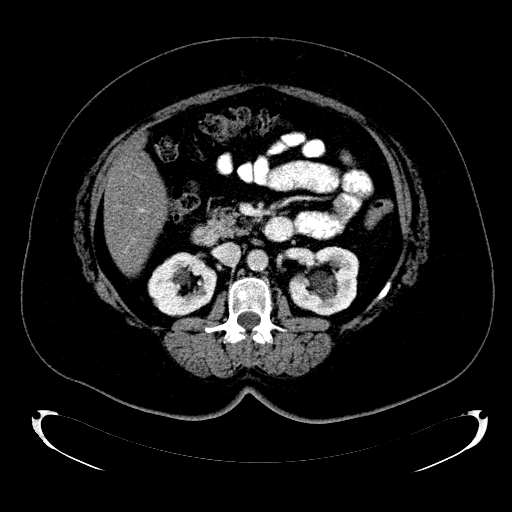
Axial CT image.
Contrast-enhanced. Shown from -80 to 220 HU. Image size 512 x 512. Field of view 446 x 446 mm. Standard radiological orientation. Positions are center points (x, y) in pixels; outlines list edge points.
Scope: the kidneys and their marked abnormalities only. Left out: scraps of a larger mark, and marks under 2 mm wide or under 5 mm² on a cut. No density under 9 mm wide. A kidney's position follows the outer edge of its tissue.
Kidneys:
Right kidney tissue: outline (180, 252) (188, 253) (189, 255) (201, 259) (210, 269) (214, 271) (217, 277) (216, 288) (211, 300) (199, 309) (191, 313) (188, 313) (187, 315) (168, 315) (158, 309) (154, 298) (150, 296) (149, 281) (152, 278) (158, 266) (160, 266) (168, 259). Left kidney tissue: outline (327, 247) (339, 247) (349, 250) (351, 253) (354, 254) (358, 259) (358, 273) (357, 289) (354, 301) (347, 309) (326, 316) (319, 315) (314, 311) (298, 307) (293, 300) (292, 294) (290, 293) (290, 281) (297, 274) (302, 274) (305, 278) (307, 289) (311, 294) (320, 297) (328, 297) (330, 295) (335, 295) (338, 292) (338, 281) (336, 280) (336, 272) (339, 269) (337, 267) (334, 267) (328, 262) (320, 264) (315, 255) (319, 250), at the level of its mid portion.
Lesion of the right kidney, medial part, 5 by 5 mm, at center (203, 292). Marked area at the sinus of the left kidney, at center (322, 284); possibly part of the collecting system rather than a lesion; average density 15 HU, darker than the nearby kidney tissue (about 130 HU).